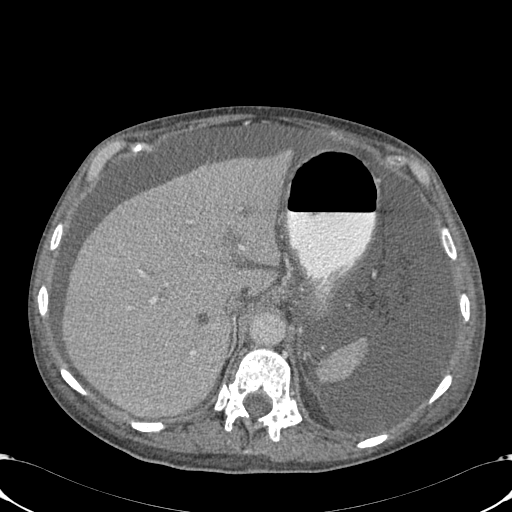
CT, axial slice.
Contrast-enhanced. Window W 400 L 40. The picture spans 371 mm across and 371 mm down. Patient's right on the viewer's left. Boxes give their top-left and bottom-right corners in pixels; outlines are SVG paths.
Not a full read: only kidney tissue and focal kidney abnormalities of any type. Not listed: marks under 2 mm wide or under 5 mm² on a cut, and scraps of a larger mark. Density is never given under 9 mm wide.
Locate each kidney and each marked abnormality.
The slice lies above the level of the kidneys, by roughly 3 cm; no kidney tissue is cut.